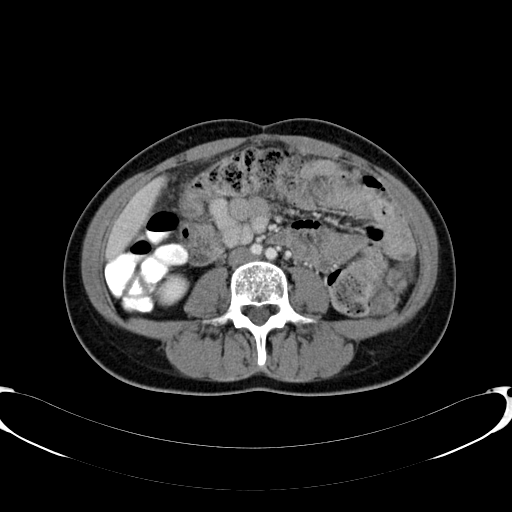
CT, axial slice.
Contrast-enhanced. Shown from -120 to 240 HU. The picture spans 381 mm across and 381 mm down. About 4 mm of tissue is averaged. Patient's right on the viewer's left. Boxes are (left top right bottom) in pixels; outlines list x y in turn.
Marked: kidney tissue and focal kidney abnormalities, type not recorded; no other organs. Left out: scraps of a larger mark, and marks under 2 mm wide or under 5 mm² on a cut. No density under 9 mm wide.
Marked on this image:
Right kidney tissue: outline (176 277 184 279 188 283 187 292 175 303 173 304 162 304 161 303 162 290 166 283 170 279), at the level of its lower pole. The left kidney is not seen on this cut.
No lesion is recorded in the right kidney on this cut.